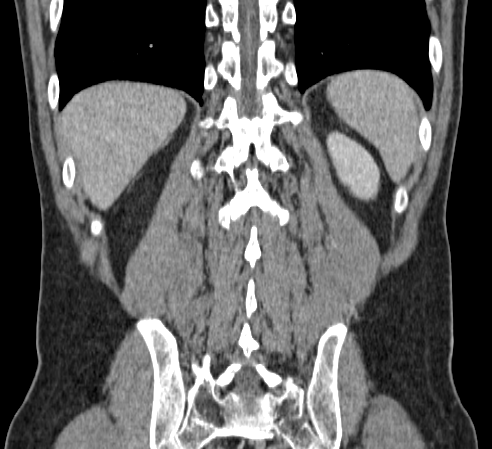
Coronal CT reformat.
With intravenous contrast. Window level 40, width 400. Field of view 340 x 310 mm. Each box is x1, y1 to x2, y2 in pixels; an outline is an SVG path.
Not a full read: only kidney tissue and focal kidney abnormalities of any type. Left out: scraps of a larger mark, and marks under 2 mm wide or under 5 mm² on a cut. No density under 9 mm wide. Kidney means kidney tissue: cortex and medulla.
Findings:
No right kidney on this image. Left kidney tissue: x1=327 y1=130 x2=382 y2=200.
No focal abnormality is marked in the left kidney on this image.